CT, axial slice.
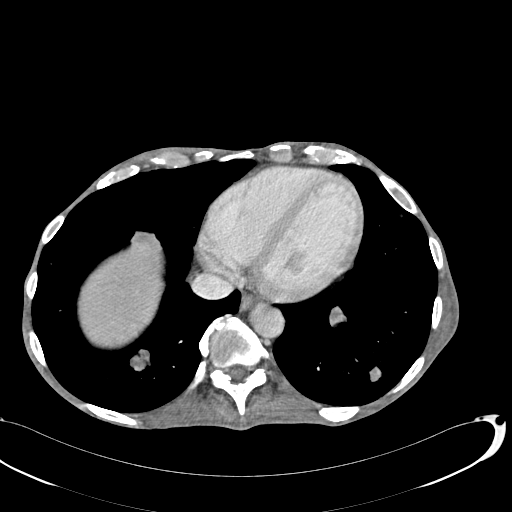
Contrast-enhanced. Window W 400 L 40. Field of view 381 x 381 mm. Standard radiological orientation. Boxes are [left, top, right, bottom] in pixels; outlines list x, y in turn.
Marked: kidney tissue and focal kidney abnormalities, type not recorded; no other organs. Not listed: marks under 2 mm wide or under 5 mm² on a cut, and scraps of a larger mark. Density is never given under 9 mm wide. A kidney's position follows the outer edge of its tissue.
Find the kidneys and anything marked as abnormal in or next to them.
No kidney is on this slice, which lies about 11 cm above the level of the kidney.